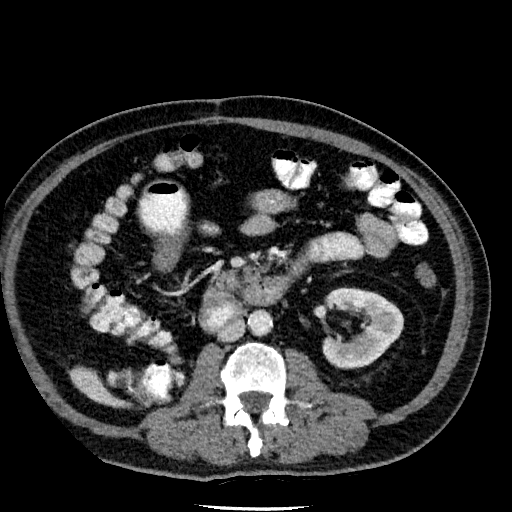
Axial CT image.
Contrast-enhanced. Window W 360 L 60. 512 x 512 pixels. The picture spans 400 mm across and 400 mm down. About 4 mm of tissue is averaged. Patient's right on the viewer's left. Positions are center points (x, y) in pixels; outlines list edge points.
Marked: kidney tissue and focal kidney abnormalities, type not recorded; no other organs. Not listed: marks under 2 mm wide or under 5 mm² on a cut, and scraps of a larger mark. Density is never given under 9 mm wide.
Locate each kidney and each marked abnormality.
There is no right kidney. Left kidney tissue: outline (339, 289) (359, 289) (365, 290) (363, 292) (364, 292) (378, 295) (392, 304) (403, 317) (403, 329) (398, 338) (377, 358) (367, 364) (356, 367) (340, 367) (333, 364) (324, 353) (323, 345) (326, 340) (348, 343) (360, 336) (364, 332) (365, 325) (369, 322) (368, 320) (360, 312) (365, 312) (365, 311) (342, 310) (334, 305) (329, 304) (329, 296).
No focal abnormality is marked in the left kidney on this image.